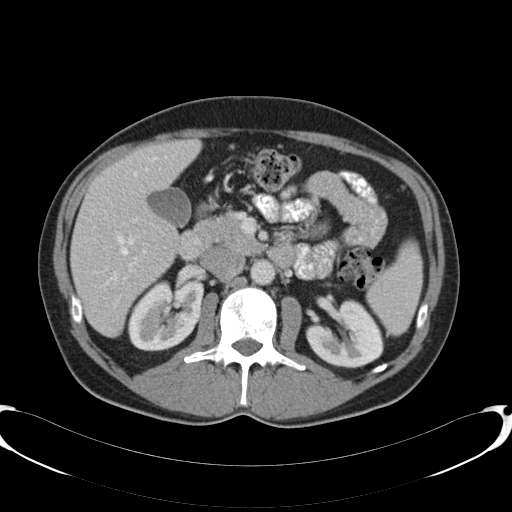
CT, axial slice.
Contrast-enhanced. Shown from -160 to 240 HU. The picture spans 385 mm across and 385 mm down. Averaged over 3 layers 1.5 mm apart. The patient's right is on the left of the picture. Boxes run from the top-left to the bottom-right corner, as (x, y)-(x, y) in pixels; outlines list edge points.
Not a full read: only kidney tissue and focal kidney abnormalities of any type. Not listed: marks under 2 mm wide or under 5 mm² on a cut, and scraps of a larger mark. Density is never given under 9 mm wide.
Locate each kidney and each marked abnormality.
The right renal parenchyma is at (127, 280)-(206, 353). Left kidney (305, 299)-(385, 369), at the level of its mid portion.
No abnormality is recorded in either kidney on this cut.